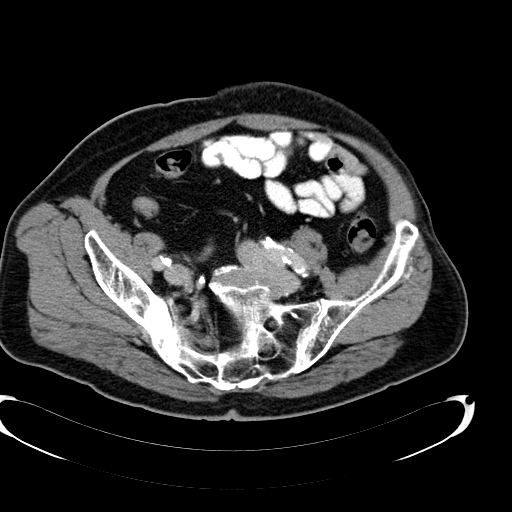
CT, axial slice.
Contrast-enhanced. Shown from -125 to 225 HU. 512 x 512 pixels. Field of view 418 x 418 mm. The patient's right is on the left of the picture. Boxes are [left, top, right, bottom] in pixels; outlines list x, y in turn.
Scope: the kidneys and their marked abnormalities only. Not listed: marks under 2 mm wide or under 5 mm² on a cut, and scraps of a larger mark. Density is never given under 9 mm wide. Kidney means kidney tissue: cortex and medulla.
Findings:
This slice is roughly 8 cm below the level of the kidneys and shows no kidney.